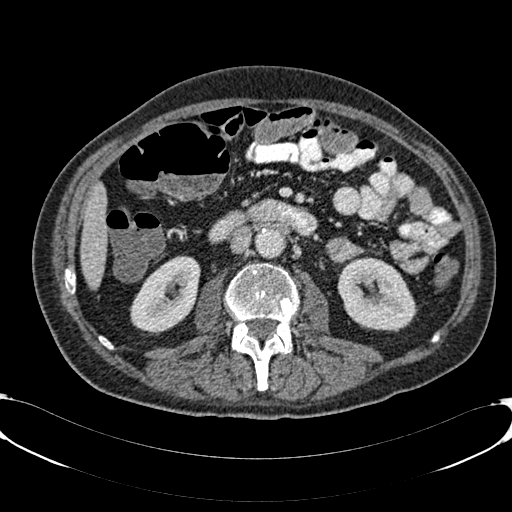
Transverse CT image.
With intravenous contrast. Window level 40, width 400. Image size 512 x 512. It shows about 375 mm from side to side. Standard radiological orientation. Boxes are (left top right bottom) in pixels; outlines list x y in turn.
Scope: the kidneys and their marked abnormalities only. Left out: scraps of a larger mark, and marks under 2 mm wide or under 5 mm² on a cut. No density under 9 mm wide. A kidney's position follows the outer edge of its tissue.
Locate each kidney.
Right kidney (130 255 202 334). Left kidney (337 256 418 332).
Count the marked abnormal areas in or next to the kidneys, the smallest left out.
None.
No focal abnormality is recorded in either kidney on this cut.